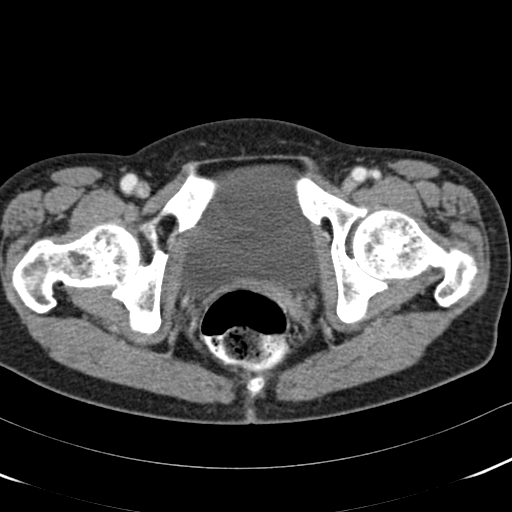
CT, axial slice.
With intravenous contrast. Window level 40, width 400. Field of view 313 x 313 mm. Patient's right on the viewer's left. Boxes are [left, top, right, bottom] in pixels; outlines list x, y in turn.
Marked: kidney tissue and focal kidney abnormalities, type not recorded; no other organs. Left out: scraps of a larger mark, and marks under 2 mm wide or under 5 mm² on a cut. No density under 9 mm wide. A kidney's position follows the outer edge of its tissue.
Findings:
This slice is roughly 18 cm below the level of the kidneys and shows no kidney.